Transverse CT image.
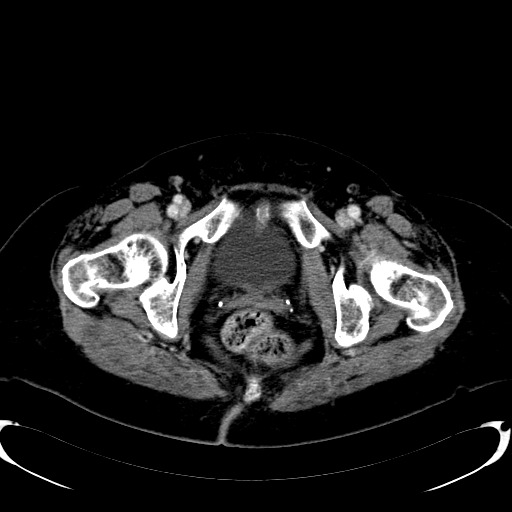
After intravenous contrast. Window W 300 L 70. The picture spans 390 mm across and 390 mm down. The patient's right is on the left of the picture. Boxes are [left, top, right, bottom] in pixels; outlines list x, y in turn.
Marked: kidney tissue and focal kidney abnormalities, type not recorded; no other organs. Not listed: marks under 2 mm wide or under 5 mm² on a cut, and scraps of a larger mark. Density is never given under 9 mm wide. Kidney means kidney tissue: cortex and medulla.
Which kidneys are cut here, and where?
No kidney is on this slice, which lies about 18 cm below the level of the kidney.
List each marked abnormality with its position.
None.